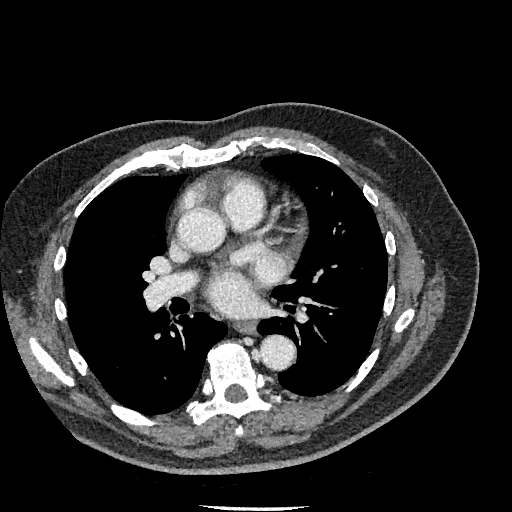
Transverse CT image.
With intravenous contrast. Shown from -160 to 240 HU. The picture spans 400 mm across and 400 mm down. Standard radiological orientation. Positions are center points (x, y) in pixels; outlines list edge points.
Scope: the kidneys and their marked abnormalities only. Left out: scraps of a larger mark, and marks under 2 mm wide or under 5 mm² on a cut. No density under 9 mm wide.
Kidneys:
No kidney is on this slice, which lies roughly 11 cm above the level of the kidney.